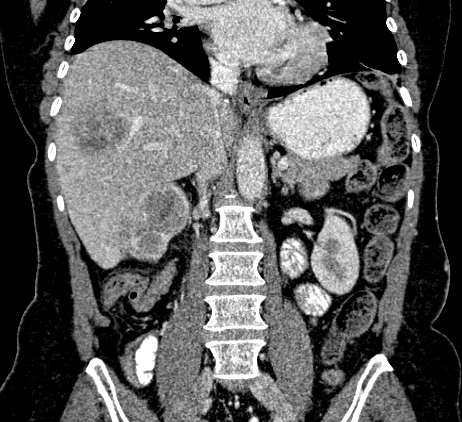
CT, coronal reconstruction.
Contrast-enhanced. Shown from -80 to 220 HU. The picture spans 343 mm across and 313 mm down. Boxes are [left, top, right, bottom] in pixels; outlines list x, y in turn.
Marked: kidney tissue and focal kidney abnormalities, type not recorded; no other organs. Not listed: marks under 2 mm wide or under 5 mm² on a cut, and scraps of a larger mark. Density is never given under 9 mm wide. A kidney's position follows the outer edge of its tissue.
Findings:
The right kidney is not seen on this cut. Left kidney tissue: outline [330, 209, 334, 209, 339, 217, 347, 223, 352, 232, 353, 242, 356, 245, 357, 255, 359, 257, 359, 273, 357, 275, 356, 282, 352, 289, 345, 294, 333, 294, 330, 292, 318, 281, 312, 269, 314, 246, 317, 243, 318, 235, 324, 227, 326, 213].
No focal lesion is recorded in the left kidney on this cut.